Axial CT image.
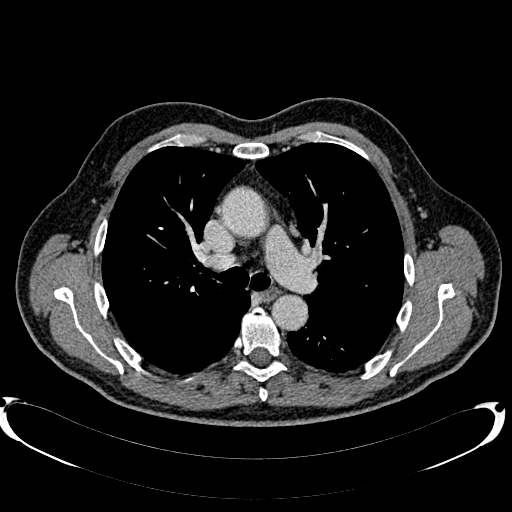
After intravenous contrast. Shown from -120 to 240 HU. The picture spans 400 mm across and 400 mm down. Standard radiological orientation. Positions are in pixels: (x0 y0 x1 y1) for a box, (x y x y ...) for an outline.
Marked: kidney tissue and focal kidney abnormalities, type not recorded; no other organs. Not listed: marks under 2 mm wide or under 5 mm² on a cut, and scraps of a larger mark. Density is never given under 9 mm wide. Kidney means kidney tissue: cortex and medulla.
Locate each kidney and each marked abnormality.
The slice lies above the level of the kidneys, by roughly 15 cm; no kidney tissue is cut.